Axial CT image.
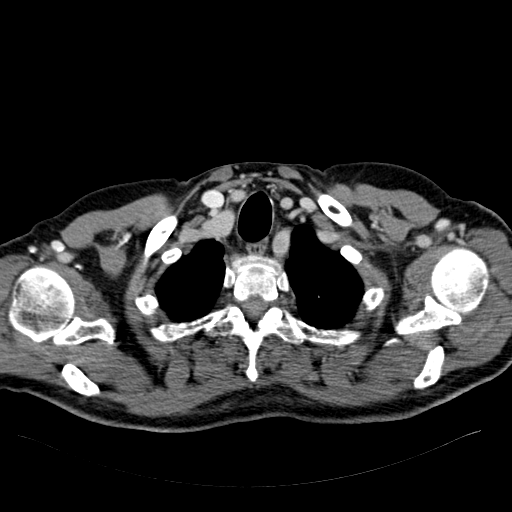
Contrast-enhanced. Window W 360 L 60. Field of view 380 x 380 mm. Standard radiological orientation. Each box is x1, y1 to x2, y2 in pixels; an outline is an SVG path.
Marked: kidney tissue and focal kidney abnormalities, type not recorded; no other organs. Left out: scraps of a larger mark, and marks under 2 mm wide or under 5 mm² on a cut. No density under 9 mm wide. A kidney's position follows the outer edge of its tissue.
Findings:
No kidney is on this slice, which lies about 25 cm above the level of the kidneys.